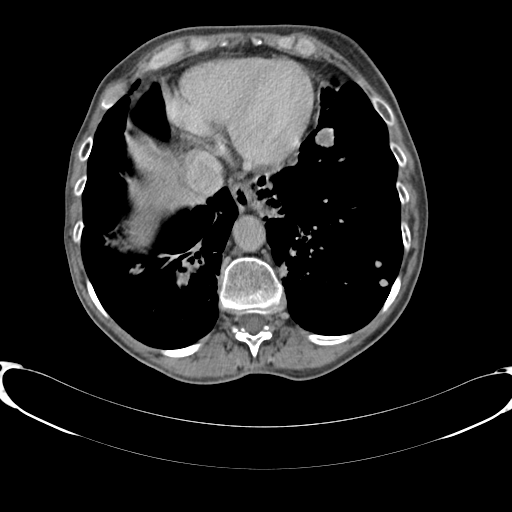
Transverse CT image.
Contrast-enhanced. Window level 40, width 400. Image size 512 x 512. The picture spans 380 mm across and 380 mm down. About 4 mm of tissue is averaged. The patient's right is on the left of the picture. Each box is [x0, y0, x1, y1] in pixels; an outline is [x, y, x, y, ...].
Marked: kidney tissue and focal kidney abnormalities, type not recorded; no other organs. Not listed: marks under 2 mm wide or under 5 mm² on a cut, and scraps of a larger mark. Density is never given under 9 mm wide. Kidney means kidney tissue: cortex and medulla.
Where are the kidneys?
No kidney is on this slice, which lies less than 3 cm above the level of the kidneys.
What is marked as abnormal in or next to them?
None.